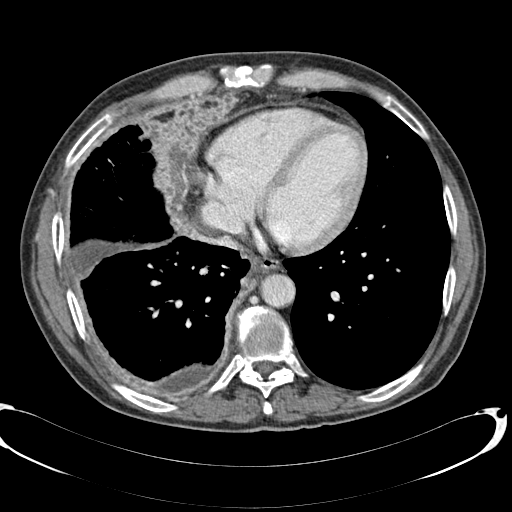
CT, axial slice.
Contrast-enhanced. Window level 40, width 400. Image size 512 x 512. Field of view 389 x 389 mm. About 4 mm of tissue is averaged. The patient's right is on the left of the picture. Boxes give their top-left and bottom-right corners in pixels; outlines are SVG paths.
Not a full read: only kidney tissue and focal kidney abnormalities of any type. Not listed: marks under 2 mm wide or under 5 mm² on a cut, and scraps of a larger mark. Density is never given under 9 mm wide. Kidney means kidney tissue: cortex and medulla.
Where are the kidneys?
The slice lies above the level of the kidney, by about 8 cm; no kidney tissue is cut.
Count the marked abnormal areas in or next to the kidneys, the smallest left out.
None.